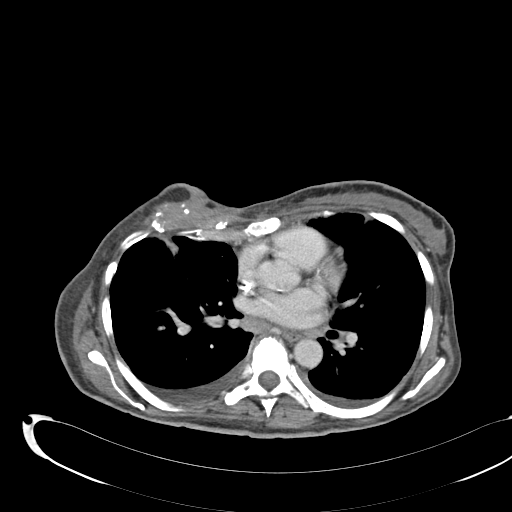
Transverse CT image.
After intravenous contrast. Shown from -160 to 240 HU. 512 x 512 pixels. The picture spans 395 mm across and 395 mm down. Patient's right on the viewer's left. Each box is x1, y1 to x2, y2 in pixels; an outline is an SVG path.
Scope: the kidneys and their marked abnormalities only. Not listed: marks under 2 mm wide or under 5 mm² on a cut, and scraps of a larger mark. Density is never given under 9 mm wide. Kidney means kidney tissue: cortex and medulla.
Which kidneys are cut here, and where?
No kidney is on this slice, which lies about 10 cm above the level of the kidneys.
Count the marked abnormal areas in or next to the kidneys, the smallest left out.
None.